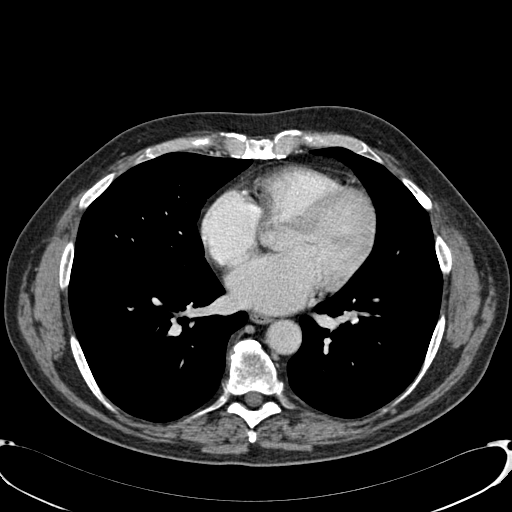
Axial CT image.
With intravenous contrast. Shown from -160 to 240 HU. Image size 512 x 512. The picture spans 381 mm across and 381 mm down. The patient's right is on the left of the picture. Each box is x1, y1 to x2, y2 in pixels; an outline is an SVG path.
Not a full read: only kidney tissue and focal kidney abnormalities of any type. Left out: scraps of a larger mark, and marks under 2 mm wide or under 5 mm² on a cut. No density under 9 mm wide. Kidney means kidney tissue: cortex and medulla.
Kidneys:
This slice is about 13 cm above the level of the kidneys and shows no kidney.